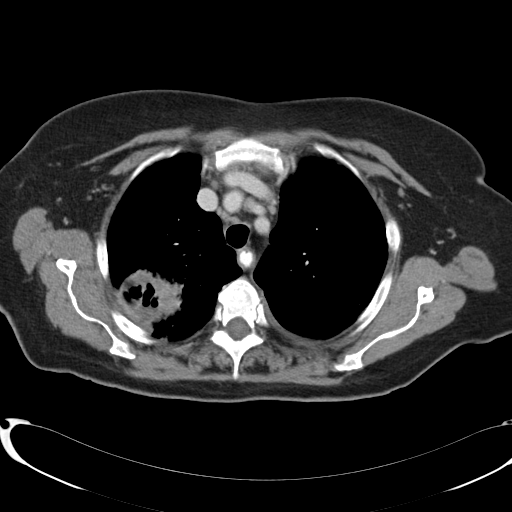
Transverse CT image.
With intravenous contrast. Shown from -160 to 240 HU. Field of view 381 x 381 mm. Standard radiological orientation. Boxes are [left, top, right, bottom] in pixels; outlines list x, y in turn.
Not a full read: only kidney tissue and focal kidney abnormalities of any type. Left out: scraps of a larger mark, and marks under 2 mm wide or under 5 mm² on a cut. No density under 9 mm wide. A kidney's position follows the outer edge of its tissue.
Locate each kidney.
This slice is about 20 cm above the level of the kidneys and shows no kidney.
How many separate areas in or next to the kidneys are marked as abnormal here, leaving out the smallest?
None.